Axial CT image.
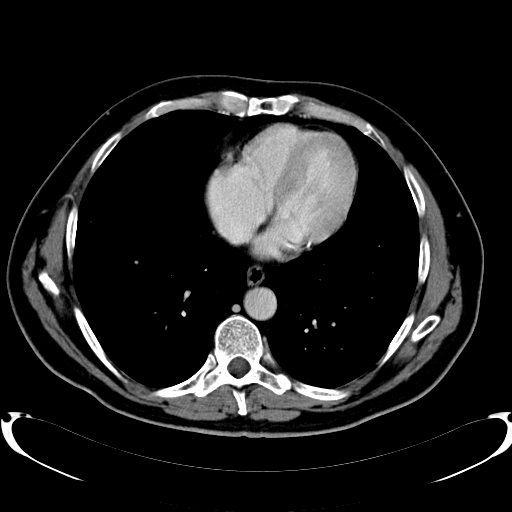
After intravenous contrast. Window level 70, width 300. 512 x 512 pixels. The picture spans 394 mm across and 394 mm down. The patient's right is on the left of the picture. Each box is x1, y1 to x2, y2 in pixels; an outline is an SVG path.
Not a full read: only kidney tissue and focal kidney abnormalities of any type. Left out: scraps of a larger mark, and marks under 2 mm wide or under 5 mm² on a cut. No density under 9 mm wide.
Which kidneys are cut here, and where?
No kidney is on this slice, which lies roughly 9 cm above the level of the kidneys.
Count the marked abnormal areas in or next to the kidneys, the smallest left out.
None.